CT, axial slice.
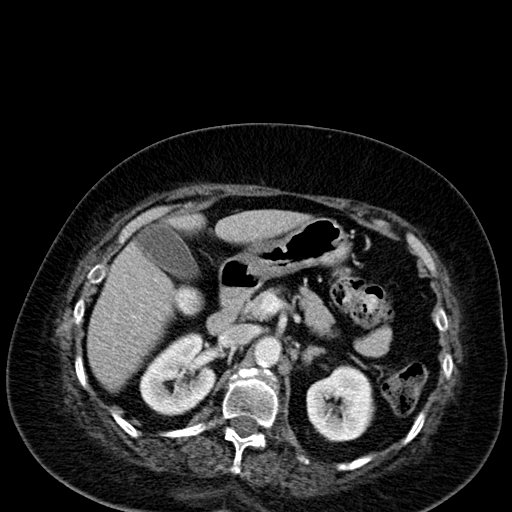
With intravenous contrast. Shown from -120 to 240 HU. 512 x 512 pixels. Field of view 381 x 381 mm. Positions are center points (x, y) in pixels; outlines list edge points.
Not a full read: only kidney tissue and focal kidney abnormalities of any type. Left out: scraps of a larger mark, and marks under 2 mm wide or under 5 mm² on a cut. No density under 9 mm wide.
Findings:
Right kidney tissue: outline (188, 336) (199, 336) (202, 339) (202, 349) (191, 363) (180, 370) (173, 380) (168, 380) (164, 384) (164, 385) (172, 394) (180, 385) (181, 387) (187, 386) (192, 380) (198, 377) (199, 372) (202, 368) (208, 368) (209, 370) (214, 372) (214, 387) (191, 410) (185, 411) (184, 413) (177, 415) (164, 415) (159, 413) (158, 411) (153, 410) (145, 402) (141, 391) (142, 378) (144, 377) (149, 367) (151, 366) (152, 362) (161, 353) (166, 351) (171, 345) (176, 343) (177, 341). Left kidney tissue: outline (339, 368) (352, 368) (353, 370) (359, 371) (370, 384) (372, 405) (370, 421) (368, 422) (366, 429) (363, 431) (363, 433) (358, 435) (356, 438) (349, 439) (348, 441) (331, 441) (330, 439) (324, 437) (310, 422) (306, 402) (306, 396) (309, 388) (314, 383) (328, 378) (333, 372) (338, 370); the slice crosses its upper third.
No focal abnormality is marked in either kidney on this image.